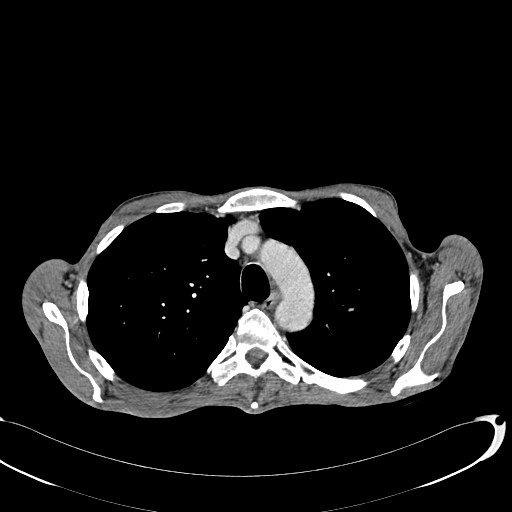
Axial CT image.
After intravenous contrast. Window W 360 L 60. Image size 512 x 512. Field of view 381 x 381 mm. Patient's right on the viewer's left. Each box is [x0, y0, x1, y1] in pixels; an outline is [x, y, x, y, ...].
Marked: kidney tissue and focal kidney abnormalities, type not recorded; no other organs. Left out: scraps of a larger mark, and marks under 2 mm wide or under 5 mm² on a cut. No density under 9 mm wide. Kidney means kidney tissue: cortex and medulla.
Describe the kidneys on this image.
No kidney is on this slice, which lies roughly 25 cm above the level of the kidney.